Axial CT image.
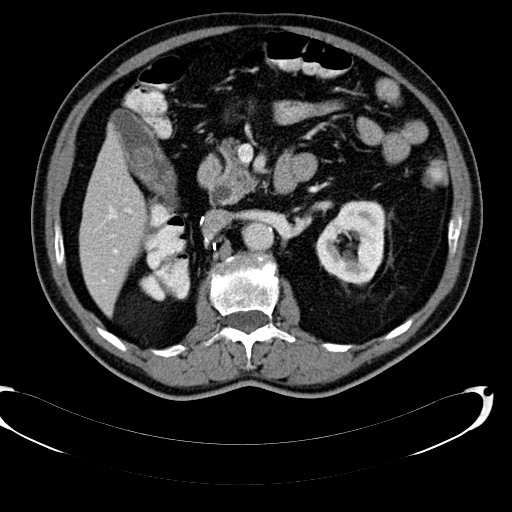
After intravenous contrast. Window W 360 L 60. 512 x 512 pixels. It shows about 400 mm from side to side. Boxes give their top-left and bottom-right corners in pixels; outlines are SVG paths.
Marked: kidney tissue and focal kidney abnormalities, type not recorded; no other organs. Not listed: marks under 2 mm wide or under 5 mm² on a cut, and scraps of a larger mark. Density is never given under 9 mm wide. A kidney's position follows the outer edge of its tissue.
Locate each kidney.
The right renal fossa holds no kidney. Left kidney x1=314 y1=199 x2=387 y2=286.
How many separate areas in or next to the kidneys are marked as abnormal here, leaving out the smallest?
None.
The left kidney shows no marked focal lesion here.